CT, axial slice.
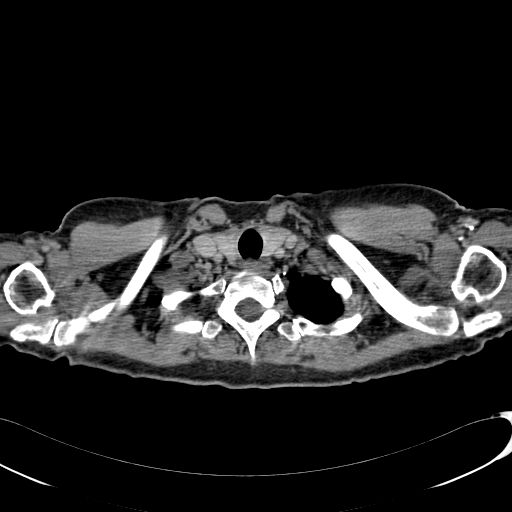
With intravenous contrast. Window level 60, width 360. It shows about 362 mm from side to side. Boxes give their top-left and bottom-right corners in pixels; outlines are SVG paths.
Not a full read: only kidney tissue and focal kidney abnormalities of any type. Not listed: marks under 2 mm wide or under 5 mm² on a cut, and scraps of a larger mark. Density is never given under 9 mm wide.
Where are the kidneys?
This slice is roughly 21 cm above the level of the kidneys and shows no kidney.
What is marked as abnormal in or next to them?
None.